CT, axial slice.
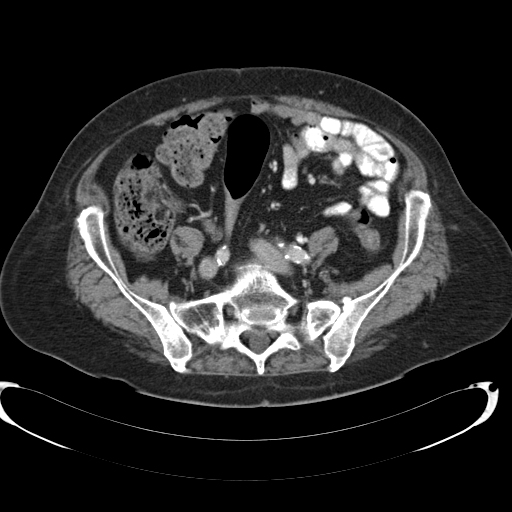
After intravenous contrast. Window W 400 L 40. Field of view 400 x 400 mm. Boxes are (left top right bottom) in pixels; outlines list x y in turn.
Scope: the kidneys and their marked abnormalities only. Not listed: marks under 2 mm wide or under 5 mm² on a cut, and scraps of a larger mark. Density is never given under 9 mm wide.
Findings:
The slice lies below the level of the kidneys, by roughly 3 cm; no kidney tissue is cut.